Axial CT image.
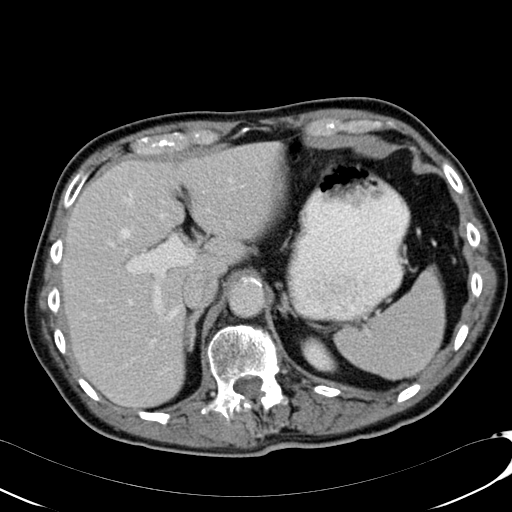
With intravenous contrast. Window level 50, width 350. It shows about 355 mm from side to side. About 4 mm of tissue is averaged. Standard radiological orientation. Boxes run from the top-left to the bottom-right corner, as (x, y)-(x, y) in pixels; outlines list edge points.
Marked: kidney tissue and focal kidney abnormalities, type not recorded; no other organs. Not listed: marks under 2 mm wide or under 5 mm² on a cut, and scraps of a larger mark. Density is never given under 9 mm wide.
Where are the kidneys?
The right kidney is not seen on this cut. Left kidney (303, 337)-(336, 372), cut through its upper pole.
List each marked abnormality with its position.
No focal abnormality is marked in the left kidney on this image.